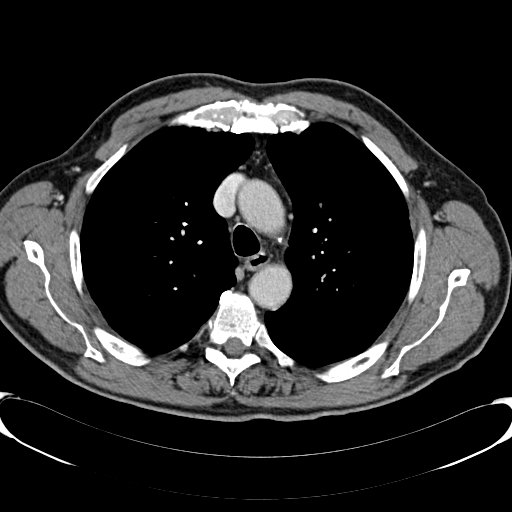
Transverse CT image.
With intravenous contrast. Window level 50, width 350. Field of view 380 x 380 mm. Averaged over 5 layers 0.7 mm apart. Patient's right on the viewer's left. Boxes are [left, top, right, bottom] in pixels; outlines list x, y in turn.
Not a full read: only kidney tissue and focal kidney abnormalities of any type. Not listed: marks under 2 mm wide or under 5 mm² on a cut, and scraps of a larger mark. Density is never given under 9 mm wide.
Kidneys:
No kidney is on this slice, which lies roughly 20 cm above the level of the kidneys.